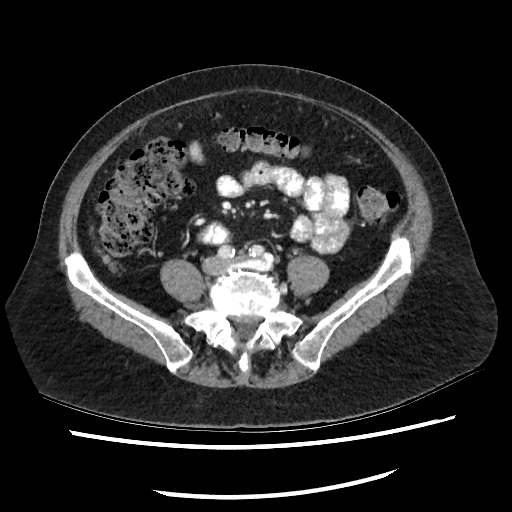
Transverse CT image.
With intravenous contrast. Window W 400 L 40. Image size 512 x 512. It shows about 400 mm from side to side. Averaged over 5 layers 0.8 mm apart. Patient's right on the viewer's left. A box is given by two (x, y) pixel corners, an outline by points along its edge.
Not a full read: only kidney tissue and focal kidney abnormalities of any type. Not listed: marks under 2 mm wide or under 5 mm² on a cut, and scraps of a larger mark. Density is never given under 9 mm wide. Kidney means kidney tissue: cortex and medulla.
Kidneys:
This slice is less than 3 cm below the level of the kidneys and shows no kidney.